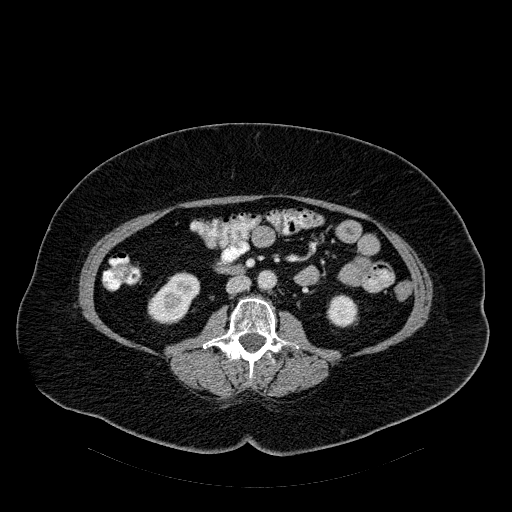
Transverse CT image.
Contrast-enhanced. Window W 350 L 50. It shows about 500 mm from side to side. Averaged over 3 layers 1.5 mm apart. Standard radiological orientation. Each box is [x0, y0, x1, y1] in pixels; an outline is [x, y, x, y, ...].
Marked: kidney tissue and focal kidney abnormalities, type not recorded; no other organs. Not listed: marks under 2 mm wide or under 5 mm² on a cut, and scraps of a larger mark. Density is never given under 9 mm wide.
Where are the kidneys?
Right kidney tissue: outline [178, 274, 187, 274, 193, 276, 199, 282, 200, 290, 192, 300, 187, 311, 182, 317, 171, 322, 158, 321, 151, 315, 149, 311, 149, 304, 152, 299], at the level of its lower pole. Left kidney tissue: outline [339, 297, 346, 298, 352, 301, 356, 308, 357, 311, 356, 320, 352, 324, 338, 325, 332, 322, 330, 319, 329, 309, 331, 306, 332, 300], cut through its lower pole.
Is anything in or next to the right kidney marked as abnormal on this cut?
No. No focal abnormality is recorded in the right kidney on this cut.
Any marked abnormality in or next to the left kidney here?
No. The left kidney shows no marked focal abnormality here.